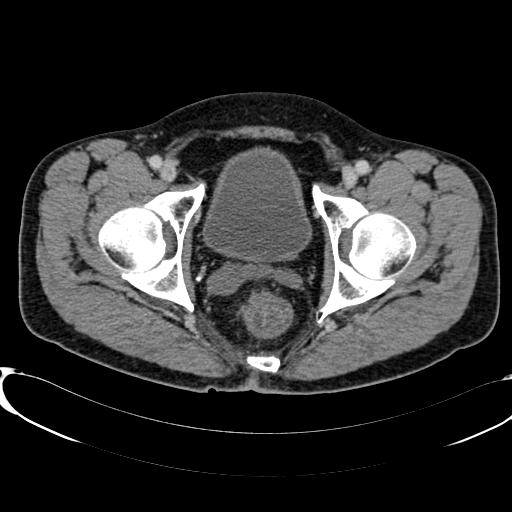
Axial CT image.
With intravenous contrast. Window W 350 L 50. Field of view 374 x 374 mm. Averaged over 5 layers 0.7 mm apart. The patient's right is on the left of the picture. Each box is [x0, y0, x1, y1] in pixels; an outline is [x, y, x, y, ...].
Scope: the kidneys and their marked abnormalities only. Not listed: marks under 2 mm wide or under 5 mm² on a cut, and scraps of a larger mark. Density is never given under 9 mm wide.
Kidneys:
The slice lies below the level of the kidneys, by about 18 cm; no kidney tissue is cut.